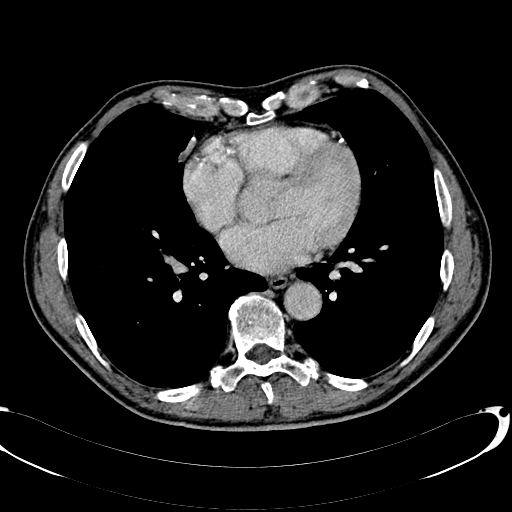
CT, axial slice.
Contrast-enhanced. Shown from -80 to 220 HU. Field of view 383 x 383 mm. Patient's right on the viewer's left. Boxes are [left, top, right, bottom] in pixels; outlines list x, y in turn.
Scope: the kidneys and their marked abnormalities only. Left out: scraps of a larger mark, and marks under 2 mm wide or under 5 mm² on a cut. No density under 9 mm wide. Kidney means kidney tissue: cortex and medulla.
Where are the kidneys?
No kidney is on this slice, which lies about 11 cm above the level of the kidneys.
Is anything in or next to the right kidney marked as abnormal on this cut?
No.
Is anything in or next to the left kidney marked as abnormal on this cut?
No.